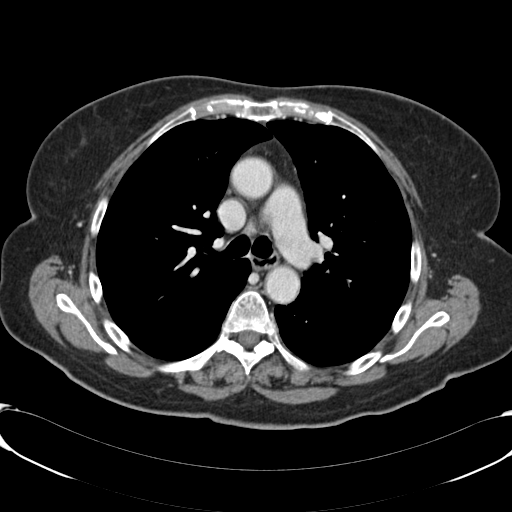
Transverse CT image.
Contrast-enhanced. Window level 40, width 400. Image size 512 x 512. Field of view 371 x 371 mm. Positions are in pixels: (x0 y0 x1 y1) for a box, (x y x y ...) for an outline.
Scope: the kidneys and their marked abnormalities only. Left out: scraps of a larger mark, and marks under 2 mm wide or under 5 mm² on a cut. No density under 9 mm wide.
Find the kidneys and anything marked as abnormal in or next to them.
The slice lies above the level of the kidneys, by roughly 14 cm; no kidney tissue is cut.